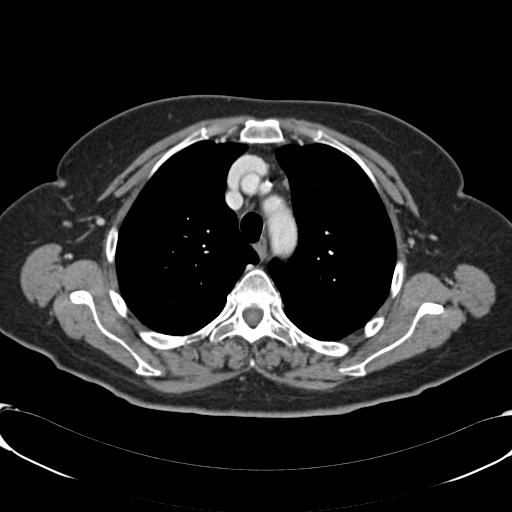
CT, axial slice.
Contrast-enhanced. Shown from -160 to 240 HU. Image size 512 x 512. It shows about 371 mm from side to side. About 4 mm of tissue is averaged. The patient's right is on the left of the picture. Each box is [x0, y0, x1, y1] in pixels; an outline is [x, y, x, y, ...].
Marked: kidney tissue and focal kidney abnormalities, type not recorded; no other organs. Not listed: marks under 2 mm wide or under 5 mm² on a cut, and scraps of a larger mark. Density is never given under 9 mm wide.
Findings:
The slice lies above the level of the kidneys, by about 18 cm; no kidney tissue is cut.